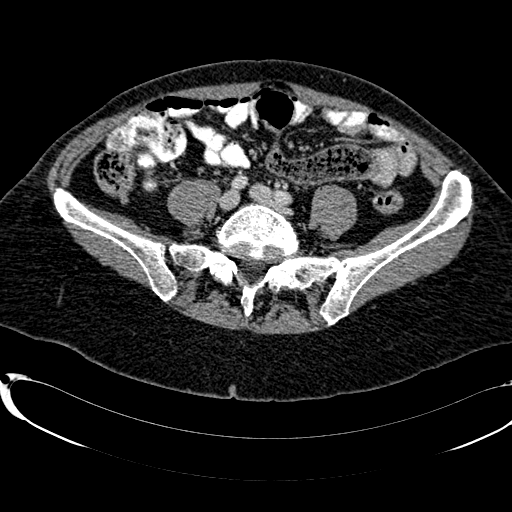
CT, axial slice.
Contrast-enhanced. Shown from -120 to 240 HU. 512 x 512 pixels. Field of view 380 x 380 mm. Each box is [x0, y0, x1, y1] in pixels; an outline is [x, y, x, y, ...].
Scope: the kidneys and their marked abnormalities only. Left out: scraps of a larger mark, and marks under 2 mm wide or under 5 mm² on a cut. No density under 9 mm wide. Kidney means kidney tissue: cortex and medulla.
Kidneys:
The slice lies below the level of the kidneys, by less than 3 cm; no kidney tissue is cut.